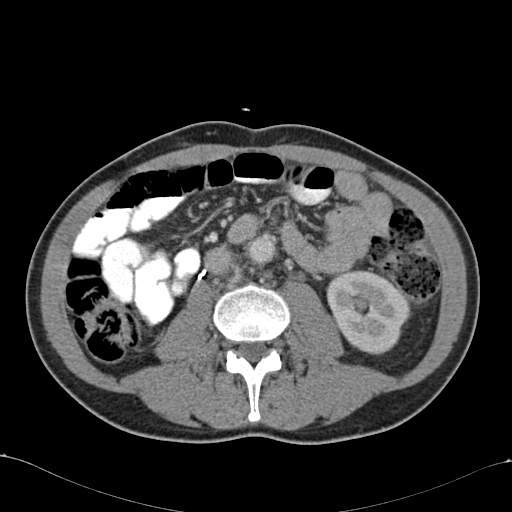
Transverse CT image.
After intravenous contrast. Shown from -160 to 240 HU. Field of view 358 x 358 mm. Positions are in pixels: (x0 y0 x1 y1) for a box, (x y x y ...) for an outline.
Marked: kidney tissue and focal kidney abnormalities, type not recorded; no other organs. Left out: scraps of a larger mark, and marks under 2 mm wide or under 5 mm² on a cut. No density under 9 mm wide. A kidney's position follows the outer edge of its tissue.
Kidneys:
The right renal fossa holds no kidney. The left renal parenchyma is at (326 270 411 355), cut through its lower third.
No focal abnormality is marked in the left kidney on this image.